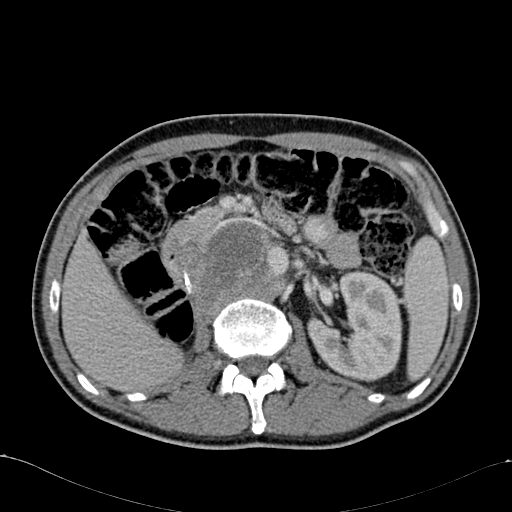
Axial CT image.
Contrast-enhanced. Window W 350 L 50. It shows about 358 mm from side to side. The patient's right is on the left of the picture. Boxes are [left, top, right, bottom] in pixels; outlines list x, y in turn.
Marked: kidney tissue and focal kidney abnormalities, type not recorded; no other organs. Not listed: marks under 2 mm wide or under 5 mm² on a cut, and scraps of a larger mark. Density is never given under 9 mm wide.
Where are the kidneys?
There is no right kidney. Left kidney [305, 270, 404, 382].
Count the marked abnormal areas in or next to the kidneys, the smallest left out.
None.
No abnormality is recorded in the left kidney on this cut.